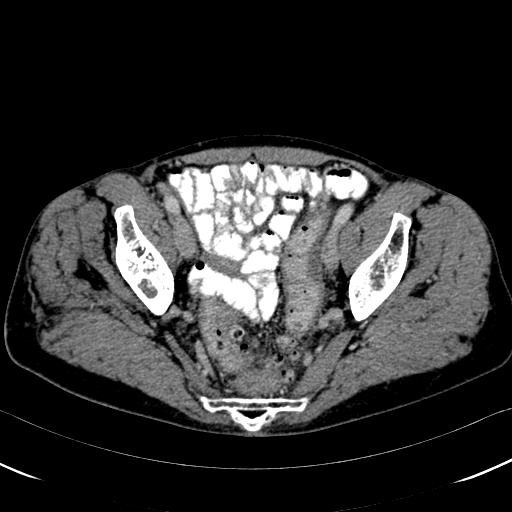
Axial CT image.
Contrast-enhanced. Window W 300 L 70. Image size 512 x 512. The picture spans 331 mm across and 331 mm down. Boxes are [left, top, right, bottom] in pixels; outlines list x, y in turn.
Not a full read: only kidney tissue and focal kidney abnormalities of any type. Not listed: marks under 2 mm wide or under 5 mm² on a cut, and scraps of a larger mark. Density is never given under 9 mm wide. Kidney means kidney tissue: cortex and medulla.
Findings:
No kidney is on this slice, which lies roughly 7 cm below the level of the kidneys.